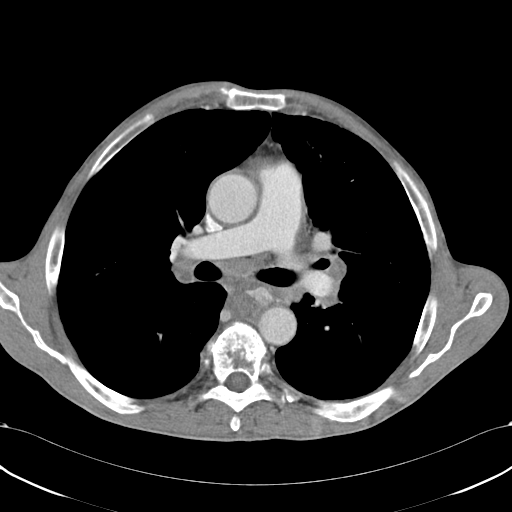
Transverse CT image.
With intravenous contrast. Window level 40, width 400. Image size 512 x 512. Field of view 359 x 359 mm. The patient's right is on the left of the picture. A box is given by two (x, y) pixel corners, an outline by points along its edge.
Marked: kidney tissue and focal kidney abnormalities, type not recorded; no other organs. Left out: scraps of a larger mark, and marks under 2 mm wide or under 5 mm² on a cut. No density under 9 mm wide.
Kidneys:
The slice lies above the level of the kidney, by roughly 19 cm; no kidney tissue is cut.